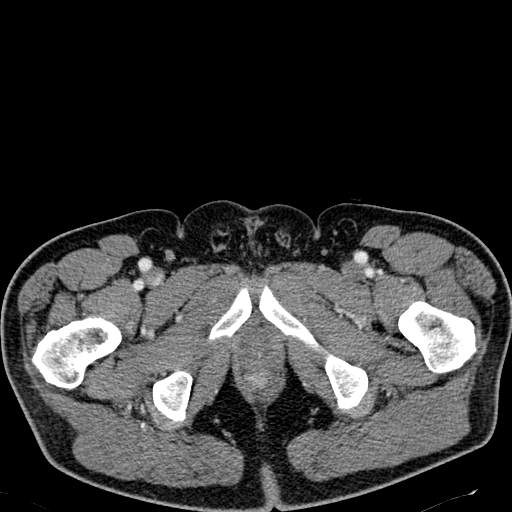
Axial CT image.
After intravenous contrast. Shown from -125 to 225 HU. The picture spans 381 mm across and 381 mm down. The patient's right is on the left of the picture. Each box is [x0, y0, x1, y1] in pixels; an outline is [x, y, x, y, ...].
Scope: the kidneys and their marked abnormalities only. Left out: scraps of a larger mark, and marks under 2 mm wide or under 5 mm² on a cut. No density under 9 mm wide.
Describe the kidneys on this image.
No kidney is on this slice, which lies roughly 24 cm below the level of the kidneys.